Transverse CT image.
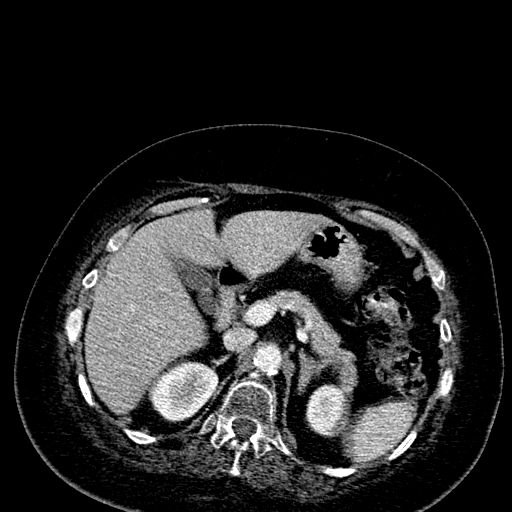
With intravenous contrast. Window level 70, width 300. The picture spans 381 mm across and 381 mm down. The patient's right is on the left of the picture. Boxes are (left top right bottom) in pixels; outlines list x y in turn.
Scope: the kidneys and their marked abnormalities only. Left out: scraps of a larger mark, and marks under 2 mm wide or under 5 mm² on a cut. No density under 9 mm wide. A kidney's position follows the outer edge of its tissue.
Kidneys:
Right kidney tissue: (150 361 220 423); the slice crosses its upper third. Left kidney (305 384 346 437), at the level of its upper third.
No focal abnormality is marked in either kidney on this image.